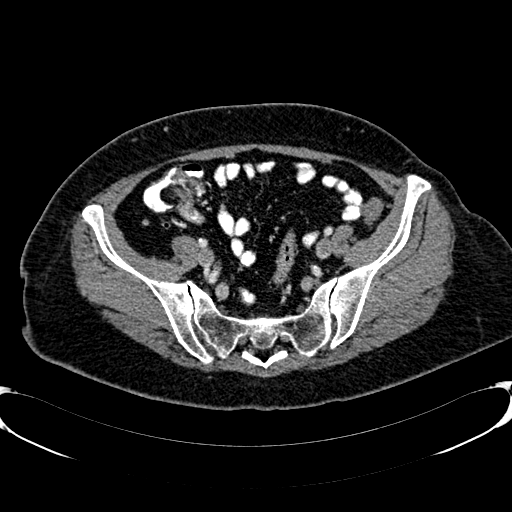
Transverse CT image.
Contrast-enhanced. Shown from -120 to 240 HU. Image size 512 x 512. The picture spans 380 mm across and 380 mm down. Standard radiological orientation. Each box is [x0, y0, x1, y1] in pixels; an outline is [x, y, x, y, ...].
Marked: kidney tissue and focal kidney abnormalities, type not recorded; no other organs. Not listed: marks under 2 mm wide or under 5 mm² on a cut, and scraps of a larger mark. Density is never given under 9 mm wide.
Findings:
No kidney is on this slice, which lies about 7 cm below the level of the kidney.